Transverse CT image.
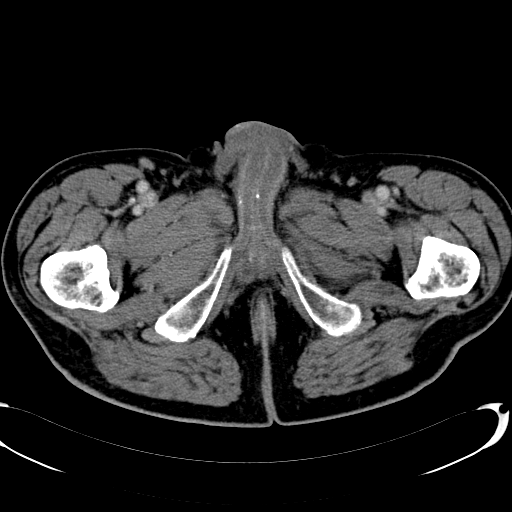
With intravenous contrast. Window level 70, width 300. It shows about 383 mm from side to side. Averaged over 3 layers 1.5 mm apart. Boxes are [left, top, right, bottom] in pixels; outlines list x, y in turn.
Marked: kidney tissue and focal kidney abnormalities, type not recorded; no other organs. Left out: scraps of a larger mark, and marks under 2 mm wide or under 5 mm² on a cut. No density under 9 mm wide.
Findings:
This slice is about 16 cm below the level of the kidneys and shows no kidney.